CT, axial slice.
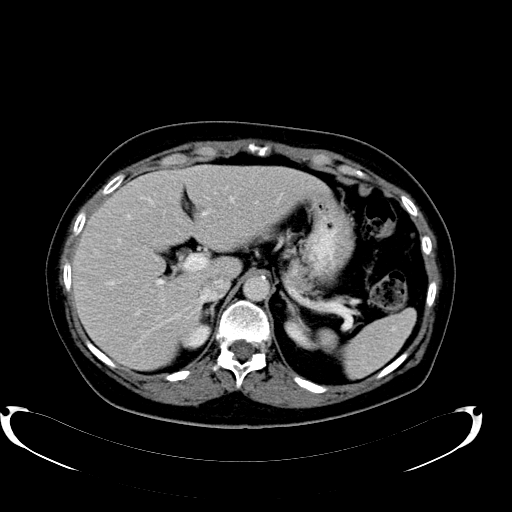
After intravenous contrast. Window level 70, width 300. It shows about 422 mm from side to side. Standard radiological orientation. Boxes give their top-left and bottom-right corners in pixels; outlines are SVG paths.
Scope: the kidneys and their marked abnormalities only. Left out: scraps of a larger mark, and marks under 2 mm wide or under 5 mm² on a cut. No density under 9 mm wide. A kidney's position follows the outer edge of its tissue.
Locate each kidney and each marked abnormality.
Right kidney tissue: x1=184 y1=323 x2=212 y2=350; the slice crosses its upper pole. Left kidney x1=283 y1=318 x2=315 y2=350, at the level of its upper pole.
No focal abnormality is marked in either kidney on this image.